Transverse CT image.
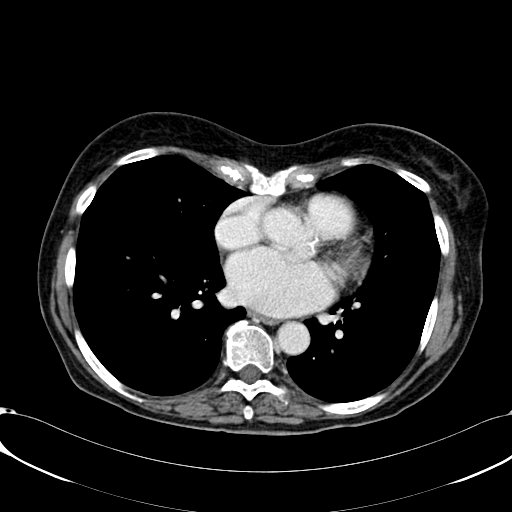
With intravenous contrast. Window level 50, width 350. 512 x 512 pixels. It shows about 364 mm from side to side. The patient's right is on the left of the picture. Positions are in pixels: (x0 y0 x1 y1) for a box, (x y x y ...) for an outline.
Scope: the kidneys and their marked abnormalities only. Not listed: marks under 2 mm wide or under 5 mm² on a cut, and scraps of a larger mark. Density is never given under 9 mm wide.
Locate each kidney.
No kidney is on this slice, which lies about 13 cm above the level of the kidneys.
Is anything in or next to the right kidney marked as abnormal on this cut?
No.
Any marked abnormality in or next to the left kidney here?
No.